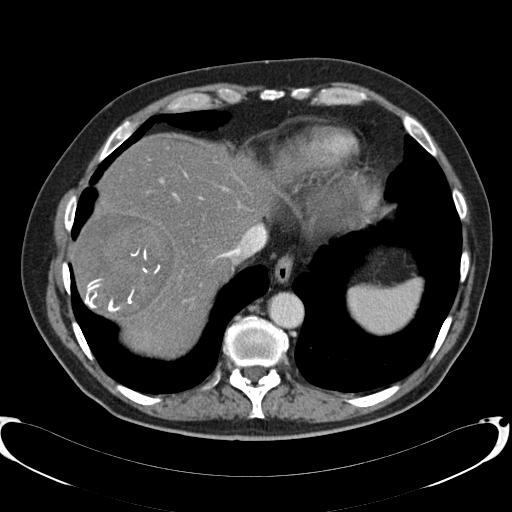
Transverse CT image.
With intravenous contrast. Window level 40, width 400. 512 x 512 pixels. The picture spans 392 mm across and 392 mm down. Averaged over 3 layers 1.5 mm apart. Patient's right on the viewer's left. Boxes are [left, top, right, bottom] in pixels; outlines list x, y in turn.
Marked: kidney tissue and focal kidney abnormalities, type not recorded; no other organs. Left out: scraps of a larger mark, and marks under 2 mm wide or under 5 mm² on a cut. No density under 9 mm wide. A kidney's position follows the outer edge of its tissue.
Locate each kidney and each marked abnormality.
No kidney is on this slice, which lies roughly 5 cm above the level of the kidneys.